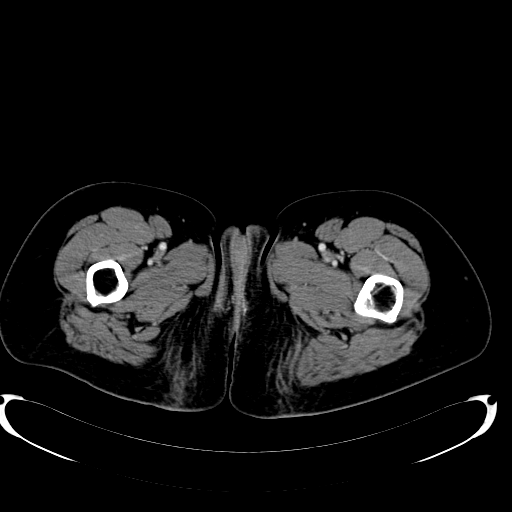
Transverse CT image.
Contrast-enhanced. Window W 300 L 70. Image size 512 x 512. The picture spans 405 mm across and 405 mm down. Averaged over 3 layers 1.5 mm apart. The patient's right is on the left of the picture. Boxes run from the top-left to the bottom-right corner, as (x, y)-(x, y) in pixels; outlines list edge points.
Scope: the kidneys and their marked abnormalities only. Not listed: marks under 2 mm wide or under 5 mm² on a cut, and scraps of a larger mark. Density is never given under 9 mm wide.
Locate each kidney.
The slice lies below the level of the kidney, by about 25 cm; no kidney tissue is cut.
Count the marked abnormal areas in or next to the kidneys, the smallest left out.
None.